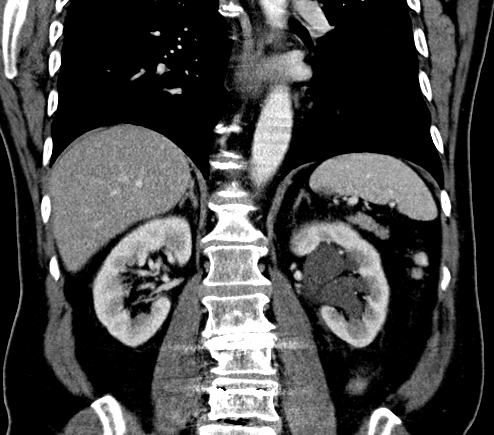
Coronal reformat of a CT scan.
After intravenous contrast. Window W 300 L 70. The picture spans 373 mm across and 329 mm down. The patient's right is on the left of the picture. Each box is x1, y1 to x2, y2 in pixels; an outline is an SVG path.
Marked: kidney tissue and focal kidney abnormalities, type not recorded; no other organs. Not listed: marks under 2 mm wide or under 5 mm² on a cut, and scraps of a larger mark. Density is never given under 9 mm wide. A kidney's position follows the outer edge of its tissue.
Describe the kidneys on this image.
Right kidney tissue: outline M167 217H180L188 223L192 236V253L189 260L185 264H181L168 251L167 247L164 245L161 248L151 252L145 258L139 260L135 264L130 265L127 268V270L123 273L122 282L128 292L123 298V307L124 311L130 316L133 321L138 320L147 314L151 310L156 300L164 297L170 300L169 313L155 335L138 347H130L114 337L97 317L93 301V280L113 247L123 237L130 234L145 223Z. Left kidney tissue: outline M311 223L346 224L358 232L368 243L373 246L379 256L388 283L389 303L383 327L374 340L367 347L356 349L345 341H343L327 327L321 316L322 308L330 306L344 315L346 319H358L361 316L366 305L367 291L364 280L358 272V270L352 263L344 249L336 243L327 241L323 242L315 250L306 255H300L294 252L291 247V243L295 234L299 229Z.
No lesion is recorded in either kidney on this cut.